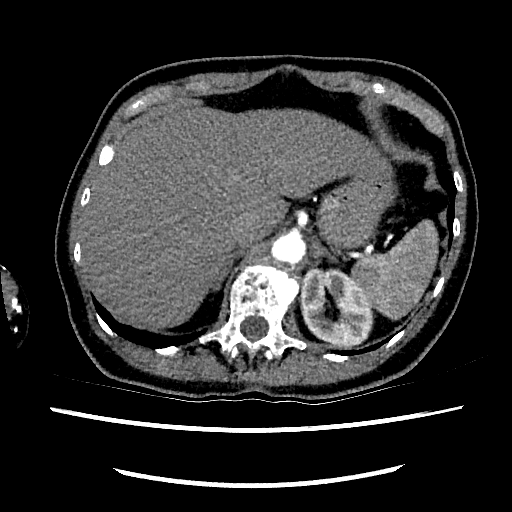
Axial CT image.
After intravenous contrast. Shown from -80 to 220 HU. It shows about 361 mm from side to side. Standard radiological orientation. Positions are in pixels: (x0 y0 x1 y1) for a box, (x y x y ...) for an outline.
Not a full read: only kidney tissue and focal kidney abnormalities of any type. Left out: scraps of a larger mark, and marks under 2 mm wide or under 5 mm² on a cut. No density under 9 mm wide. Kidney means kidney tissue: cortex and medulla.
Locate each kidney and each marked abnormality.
The right kidney is not seen on this cut. Left kidney tissue: (300 268 374 347).
No focal abnormality is recorded in the left kidney on this cut.